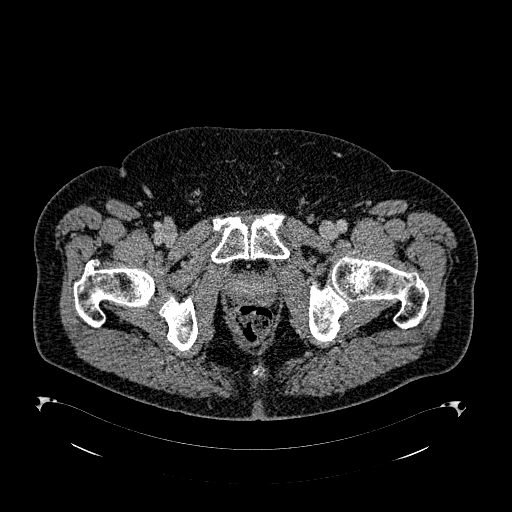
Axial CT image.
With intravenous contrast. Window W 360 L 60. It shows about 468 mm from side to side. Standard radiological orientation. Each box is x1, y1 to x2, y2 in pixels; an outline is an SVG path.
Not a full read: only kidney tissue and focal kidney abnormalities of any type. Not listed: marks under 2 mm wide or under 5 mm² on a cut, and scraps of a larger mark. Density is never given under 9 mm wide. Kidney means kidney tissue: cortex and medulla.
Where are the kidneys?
This slice is about 24 cm below the level of the kidneys and shows no kidney.
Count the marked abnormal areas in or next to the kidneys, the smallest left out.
None.